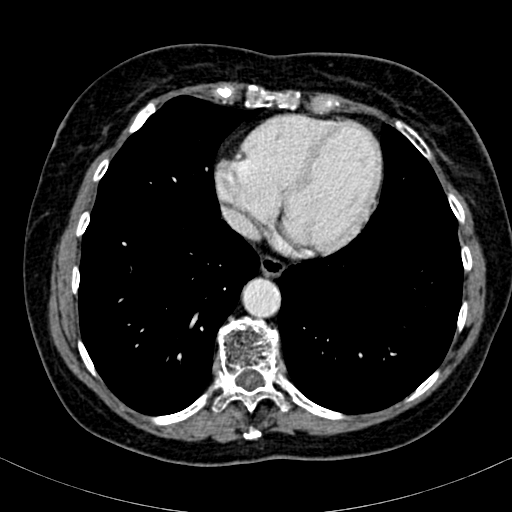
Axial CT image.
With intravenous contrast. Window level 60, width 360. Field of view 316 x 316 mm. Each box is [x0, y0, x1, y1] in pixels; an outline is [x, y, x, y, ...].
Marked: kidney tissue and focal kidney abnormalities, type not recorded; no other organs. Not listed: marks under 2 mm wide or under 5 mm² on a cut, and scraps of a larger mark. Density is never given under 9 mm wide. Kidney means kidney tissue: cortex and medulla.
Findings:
This slice is less than 3 cm above the level of the kidneys and shows no kidney.